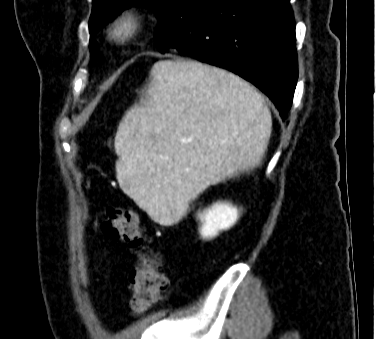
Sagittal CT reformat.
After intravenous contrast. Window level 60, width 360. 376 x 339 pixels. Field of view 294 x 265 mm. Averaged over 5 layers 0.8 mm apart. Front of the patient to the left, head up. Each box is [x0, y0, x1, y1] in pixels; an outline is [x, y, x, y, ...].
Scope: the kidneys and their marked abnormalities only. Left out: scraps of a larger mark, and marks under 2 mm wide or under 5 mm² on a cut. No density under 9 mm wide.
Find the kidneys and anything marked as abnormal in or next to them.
Left kidney tissue: [196, 201, 240, 240].
No focal abnormality is marked in the left kidney on this image.